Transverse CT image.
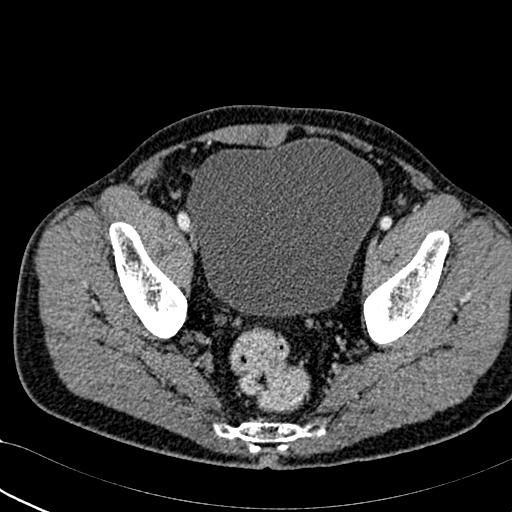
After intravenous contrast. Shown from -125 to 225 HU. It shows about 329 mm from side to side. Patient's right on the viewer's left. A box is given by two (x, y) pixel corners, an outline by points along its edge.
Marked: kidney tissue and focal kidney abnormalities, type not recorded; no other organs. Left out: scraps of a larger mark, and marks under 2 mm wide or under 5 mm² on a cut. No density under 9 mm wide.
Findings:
This slice is about 13 cm below the level of the kidney and shows no kidney.